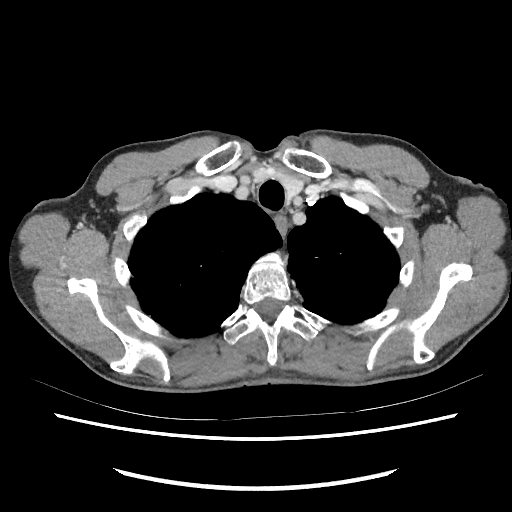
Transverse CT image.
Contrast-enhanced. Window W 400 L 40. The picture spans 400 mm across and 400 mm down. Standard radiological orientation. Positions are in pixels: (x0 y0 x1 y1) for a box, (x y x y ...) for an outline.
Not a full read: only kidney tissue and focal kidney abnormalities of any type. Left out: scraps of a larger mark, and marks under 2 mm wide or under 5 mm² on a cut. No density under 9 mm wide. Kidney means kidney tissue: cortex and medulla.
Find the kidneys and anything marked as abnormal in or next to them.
No kidney is on this slice, which lies roughly 24 cm above the level of the kidneys.